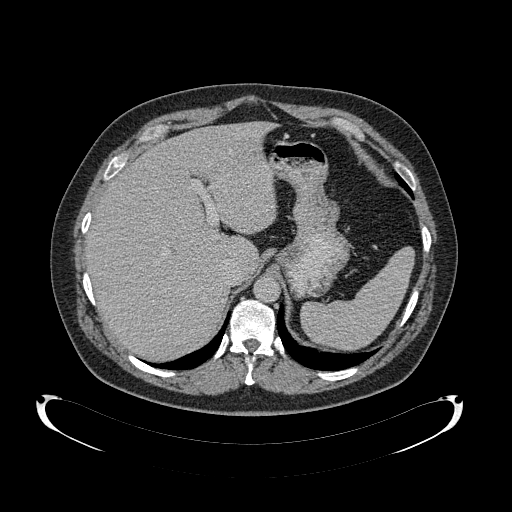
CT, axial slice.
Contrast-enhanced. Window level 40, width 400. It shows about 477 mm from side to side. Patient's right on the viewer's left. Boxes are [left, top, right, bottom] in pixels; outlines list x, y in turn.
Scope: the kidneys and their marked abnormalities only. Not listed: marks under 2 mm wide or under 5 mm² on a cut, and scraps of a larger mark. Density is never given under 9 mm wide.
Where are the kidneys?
This slice is about 3 cm above the level of the kidneys and shows no kidney.
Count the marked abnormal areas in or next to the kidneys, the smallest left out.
None.